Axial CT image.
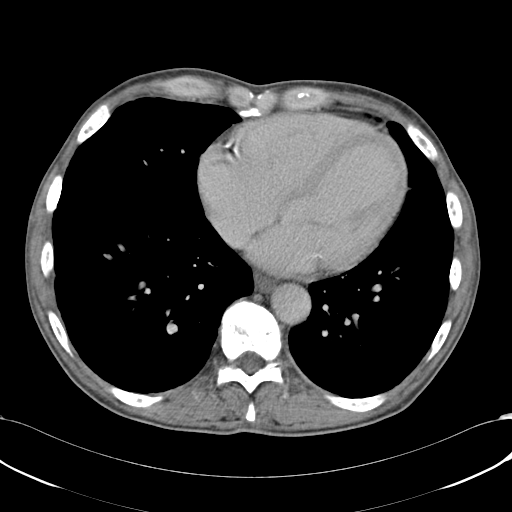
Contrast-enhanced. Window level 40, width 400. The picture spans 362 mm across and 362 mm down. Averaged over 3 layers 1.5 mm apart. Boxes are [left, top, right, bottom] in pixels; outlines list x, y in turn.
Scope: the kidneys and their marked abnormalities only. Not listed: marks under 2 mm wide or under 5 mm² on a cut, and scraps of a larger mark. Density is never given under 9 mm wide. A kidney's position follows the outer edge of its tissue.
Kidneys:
The slice lies above the level of the kidneys, by roughly 7 cm; no kidney tissue is cut.